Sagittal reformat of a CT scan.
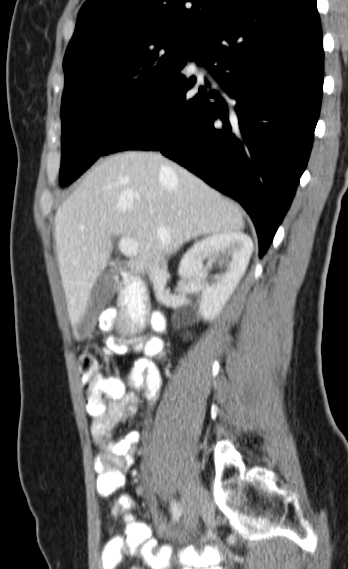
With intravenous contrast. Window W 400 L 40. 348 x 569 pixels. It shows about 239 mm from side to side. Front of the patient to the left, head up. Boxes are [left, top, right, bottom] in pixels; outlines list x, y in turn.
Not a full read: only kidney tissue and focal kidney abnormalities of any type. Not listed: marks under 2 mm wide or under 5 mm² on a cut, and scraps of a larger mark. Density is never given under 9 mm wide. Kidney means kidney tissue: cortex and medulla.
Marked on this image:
The right renal parenchyma is at [176, 230, 256, 321].
The right kidney shows no marked focal abnormality here.